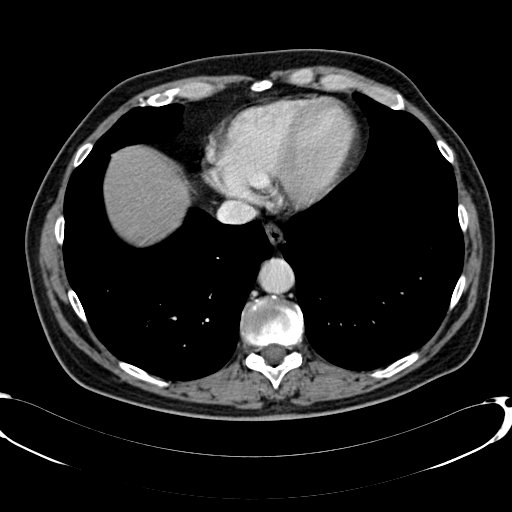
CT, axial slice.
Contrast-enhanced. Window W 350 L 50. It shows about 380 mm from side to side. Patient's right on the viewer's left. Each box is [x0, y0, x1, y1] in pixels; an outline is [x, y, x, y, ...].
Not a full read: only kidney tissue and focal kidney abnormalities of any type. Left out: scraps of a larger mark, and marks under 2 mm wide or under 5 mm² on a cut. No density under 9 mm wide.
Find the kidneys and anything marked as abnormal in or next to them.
This slice is roughly 3 cm above the level of the kidneys and shows no kidney.